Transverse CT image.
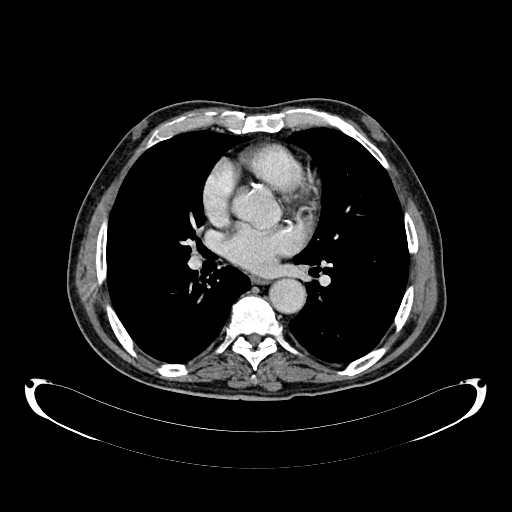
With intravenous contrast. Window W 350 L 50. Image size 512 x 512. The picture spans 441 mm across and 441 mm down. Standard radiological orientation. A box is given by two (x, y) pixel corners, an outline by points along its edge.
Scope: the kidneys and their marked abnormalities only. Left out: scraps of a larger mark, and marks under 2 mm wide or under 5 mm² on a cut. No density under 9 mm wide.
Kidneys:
This slice is roughly 12 cm above the level of the kidneys and shows no kidney.